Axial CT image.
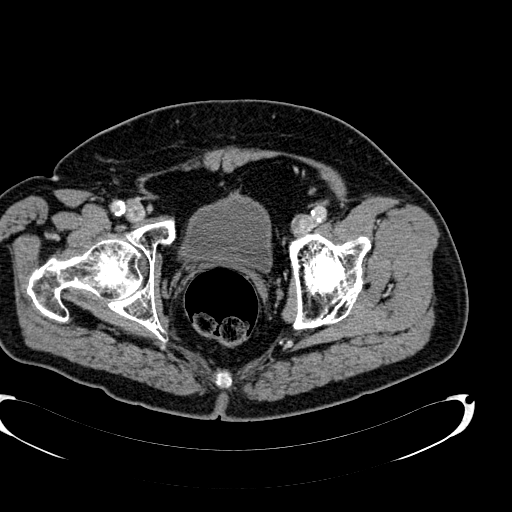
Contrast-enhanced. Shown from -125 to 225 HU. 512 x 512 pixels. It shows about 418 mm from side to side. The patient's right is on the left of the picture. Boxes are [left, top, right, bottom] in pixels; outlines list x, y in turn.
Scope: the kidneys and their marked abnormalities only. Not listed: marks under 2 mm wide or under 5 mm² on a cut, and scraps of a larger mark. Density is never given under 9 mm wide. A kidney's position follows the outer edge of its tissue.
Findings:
This slice is about 14 cm below the level of the kidneys and shows no kidney.